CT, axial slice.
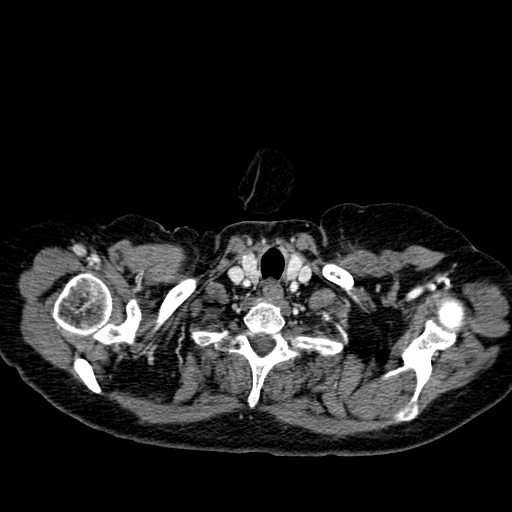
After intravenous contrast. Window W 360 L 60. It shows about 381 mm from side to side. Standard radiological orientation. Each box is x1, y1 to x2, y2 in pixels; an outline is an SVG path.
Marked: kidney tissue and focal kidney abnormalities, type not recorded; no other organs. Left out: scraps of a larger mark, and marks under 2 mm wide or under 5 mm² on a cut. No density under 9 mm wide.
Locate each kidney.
No kidney is on this slice, which lies about 21 cm above the level of the kidneys.
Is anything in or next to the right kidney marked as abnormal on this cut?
No.
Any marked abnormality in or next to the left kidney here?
No.